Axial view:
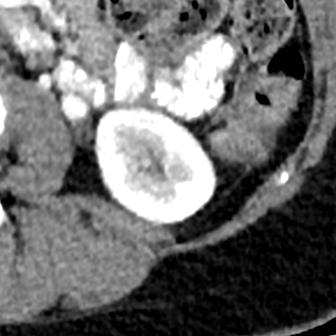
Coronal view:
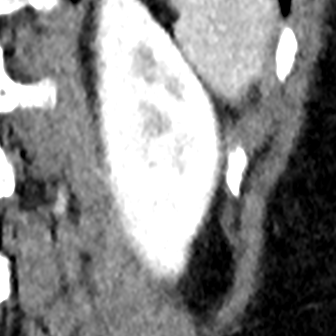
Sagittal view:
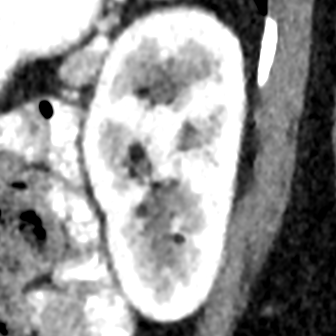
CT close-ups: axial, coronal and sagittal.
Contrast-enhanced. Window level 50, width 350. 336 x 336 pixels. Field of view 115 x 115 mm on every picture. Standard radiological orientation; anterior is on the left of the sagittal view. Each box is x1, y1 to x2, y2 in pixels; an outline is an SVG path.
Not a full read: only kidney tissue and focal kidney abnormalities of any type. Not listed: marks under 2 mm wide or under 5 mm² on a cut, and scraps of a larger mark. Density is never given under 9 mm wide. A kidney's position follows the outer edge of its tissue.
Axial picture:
Left kidney tissue: outline M133 107L150 110L176 122L190 135L207 158L213 173V188L209 201L196 214L178 221L154 223L141 218V214L118 202L109 192L101 171L97 151V134L100 128V122L113 110L129 109Z, at the level of its lower pole.
No focal abnormality is marked in the left kidney on this image.
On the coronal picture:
Left kidney tissue: outline M109 0H136L147 11L180 52L189 69L202 85L207 97L214 106V120L218 128V157L214 165L213 190L210 195L209 206L198 220L197 230L192 241V251L184 260L183 268L172 274H157L151 271L135 244L125 214L117 206L116 195L111 186V171L105 159L104 125L100 119V102L95 90L97 79L98 45L100 42V25L104 18Z.
No abnormality is recorded in the left kidney on this cut.
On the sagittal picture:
Left kidney tissue: outline M159 9H179L200 12L226 25L231 30L242 49L244 55V73L247 82L246 111L242 122V144L237 161V176L233 192V204L227 219V234L221 266L212 288L198 307L184 318L169 323L156 322L142 314L128 298L121 284L108 247L107 214L89 181L88 169L83 151L86 119L98 88V83L103 70V63L107 55L126 28L142 16Z.
No focal abnormality is marked in the left kidney on this image.